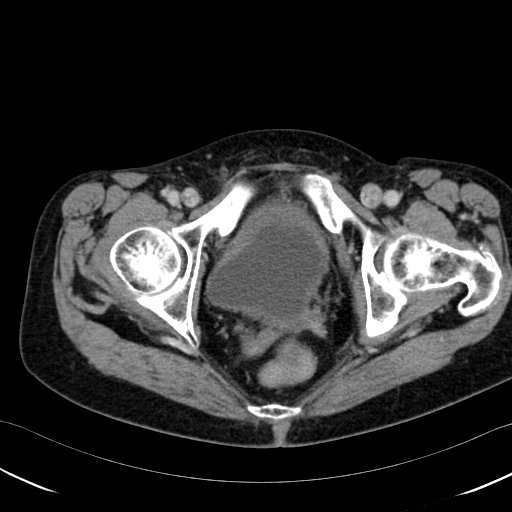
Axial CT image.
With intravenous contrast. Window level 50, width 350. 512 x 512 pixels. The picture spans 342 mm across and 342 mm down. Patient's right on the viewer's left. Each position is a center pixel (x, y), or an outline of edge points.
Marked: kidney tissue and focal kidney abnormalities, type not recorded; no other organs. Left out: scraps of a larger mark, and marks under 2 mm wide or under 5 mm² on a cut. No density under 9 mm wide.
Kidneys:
The slice lies below the level of the kidneys, by about 14 cm; no kidney tissue is cut.